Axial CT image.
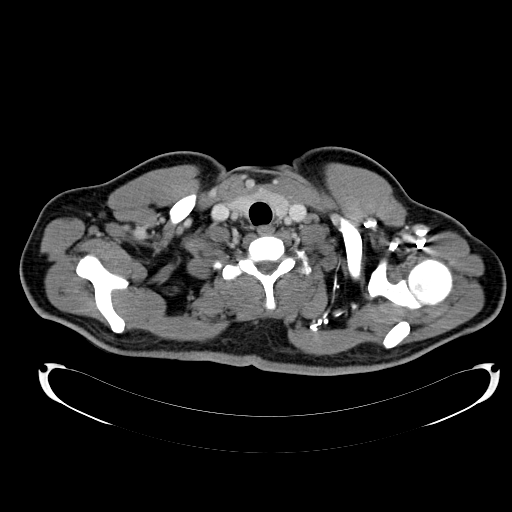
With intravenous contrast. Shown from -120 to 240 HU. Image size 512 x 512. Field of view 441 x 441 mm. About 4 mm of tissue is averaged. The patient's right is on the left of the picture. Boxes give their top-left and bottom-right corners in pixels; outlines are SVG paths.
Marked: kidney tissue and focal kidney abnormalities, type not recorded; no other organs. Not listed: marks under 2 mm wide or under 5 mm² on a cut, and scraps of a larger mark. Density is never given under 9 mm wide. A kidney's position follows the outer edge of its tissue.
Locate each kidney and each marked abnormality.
This slice is roughly 25 cm above the level of the kidneys and shows no kidney.